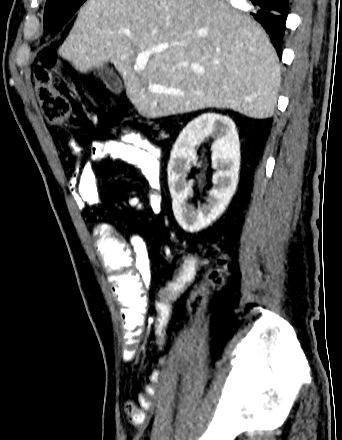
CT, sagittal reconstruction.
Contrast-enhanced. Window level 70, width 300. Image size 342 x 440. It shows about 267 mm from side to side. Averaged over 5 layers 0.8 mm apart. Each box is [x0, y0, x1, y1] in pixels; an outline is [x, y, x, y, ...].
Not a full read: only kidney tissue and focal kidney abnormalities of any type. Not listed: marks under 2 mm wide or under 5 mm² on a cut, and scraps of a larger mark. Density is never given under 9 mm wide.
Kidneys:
Right kidney tissue: [164, 110, 243, 234].
No lesion is recorded in the right kidney on this cut.